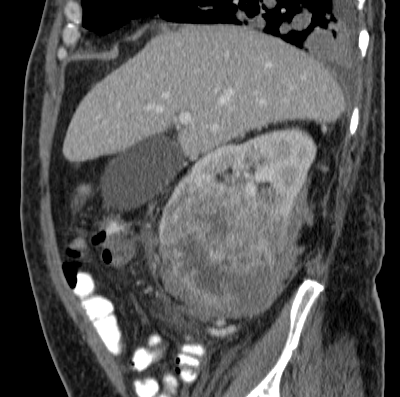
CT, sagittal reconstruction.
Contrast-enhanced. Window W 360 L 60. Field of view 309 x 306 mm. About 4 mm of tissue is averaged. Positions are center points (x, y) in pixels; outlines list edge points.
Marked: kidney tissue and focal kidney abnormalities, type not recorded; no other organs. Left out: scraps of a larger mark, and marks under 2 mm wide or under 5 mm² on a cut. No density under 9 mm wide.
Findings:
Right kidney tissue: outline (283, 129) (301, 130) (311, 137) (316, 147) (314, 160) (310, 166) (303, 186) (303, 188) (306, 189) (306, 195) (303, 194) (298, 196) (293, 204) (292, 210) (259, 210) (262, 203) (268, 200) (261, 194) (270, 194) (270, 186) (264, 182) (261, 182) (254, 187) (230, 185) (229, 181) (232, 181) (236, 178) (231, 169) (228, 169) (217, 176) (216, 178) (220, 183) (199, 182) (191, 185) (187, 189) (177, 192) (174, 195) (174, 198) (169, 198) (169, 193) (192, 169) (195, 163) (206, 154) (217, 149) (219, 146) (224, 146) (227, 144) (242, 144) (255, 136) (264, 134) (272, 130).
Abnormality of the right kidney, 137 by 114 mm, outline (204, 181) (242, 185) (247, 187) (258, 187) (257, 195) (268, 199) (268, 202) (265, 202) (259, 209) (260, 210) (291, 210) (297, 196) (303, 194) (306, 196) (308, 200) (310, 211) (315, 216) (311, 222) (303, 225) (300, 229) (299, 232) (302, 234) (297, 240) (298, 243) (296, 245) (303, 250) (297, 257) (298, 262) (295, 266) (297, 268) (300, 270) (293, 272) (291, 273) (294, 274) (294, 277) (290, 278) (287, 281) (287, 286) (282, 291) (282, 293) (277, 297) (278, 299) (274, 301) (268, 309) (264, 309) (260, 315) (252, 315) (250, 317) (241, 319) (196, 319) (192, 315) (200, 315) (200, 313) (196, 313) (188, 309) (181, 309) (186, 302) (184, 299) (171, 298) (169, 300) (169, 303) (164, 303) (160, 299) (162, 297) (158, 293) (158, 288) (162, 286) (163, 281) (161, 280) (161, 275) (159, 274) (160, 268) (158, 261) (163, 257) (159, 253) (158, 246) (156, 244) (146, 245) (146, 242) (149, 239) (153, 239) (159, 234) (160, 224) (163, 220) (163, 217) (161, 215) (165, 210) (168, 199) (173, 198) (176, 192) (183, 190) (196, 182); mean about 50 HU, darker than the nearby kidney tissue (about 90 HU).